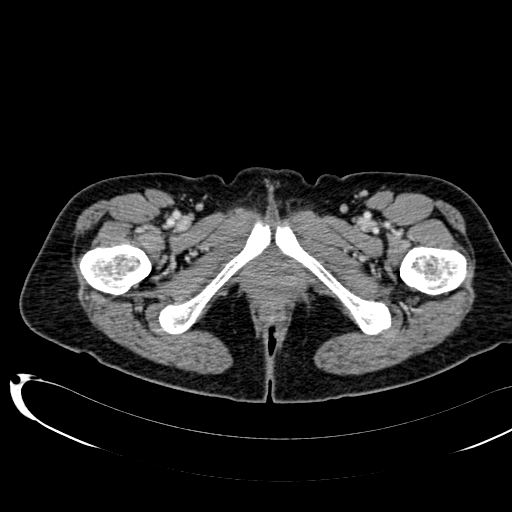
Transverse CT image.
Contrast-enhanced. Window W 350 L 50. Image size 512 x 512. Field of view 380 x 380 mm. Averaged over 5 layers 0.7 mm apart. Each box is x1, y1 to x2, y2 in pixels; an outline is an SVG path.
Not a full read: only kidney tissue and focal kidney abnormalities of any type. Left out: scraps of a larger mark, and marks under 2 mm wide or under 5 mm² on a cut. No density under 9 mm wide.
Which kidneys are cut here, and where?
No kidney is on this slice, which lies about 21 cm below the level of the kidneys.
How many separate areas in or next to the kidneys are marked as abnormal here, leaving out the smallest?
None.